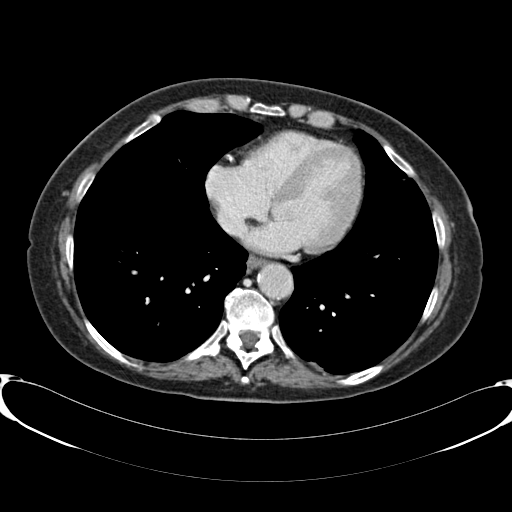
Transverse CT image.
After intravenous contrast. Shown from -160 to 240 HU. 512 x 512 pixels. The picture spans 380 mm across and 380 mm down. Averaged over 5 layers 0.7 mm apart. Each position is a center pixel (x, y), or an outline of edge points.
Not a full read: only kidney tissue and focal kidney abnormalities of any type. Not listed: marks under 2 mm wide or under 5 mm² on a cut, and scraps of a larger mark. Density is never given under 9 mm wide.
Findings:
The slice lies above the level of the kidney, by roughly 12 cm; no kidney tissue is cut.